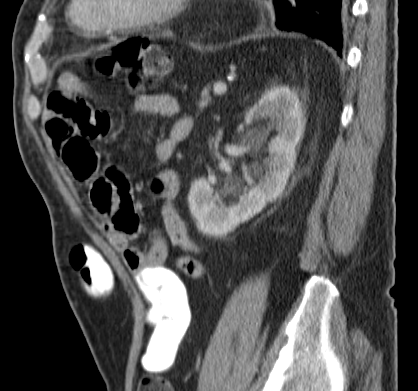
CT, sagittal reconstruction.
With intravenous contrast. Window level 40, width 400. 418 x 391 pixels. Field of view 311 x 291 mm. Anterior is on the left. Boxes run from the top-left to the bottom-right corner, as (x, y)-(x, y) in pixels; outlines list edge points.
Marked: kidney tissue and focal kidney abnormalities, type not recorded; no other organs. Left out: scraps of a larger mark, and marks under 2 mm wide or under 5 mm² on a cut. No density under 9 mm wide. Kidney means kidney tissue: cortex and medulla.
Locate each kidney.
Left kidney (186, 83)-(307, 238).
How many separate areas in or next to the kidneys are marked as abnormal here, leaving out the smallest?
None.
The left kidney shows no marked abnormality here.